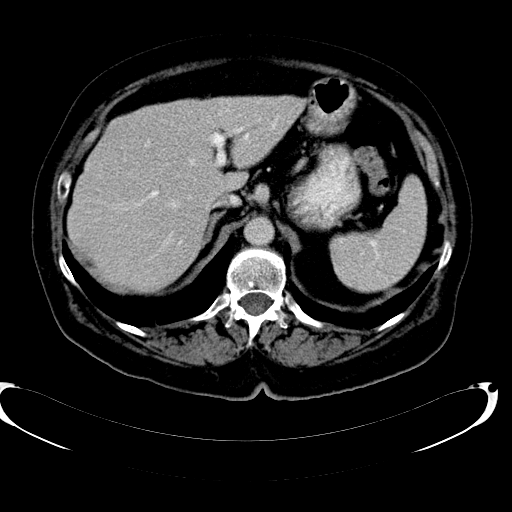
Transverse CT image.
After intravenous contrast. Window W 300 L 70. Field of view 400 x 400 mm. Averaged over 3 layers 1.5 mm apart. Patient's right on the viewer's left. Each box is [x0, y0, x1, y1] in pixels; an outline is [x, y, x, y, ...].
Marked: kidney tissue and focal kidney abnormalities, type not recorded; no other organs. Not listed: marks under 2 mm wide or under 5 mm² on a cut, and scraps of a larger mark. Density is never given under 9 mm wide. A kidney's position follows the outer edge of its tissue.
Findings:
The slice lies above the level of the kidneys, by less than 3 cm; no kidney tissue is cut.